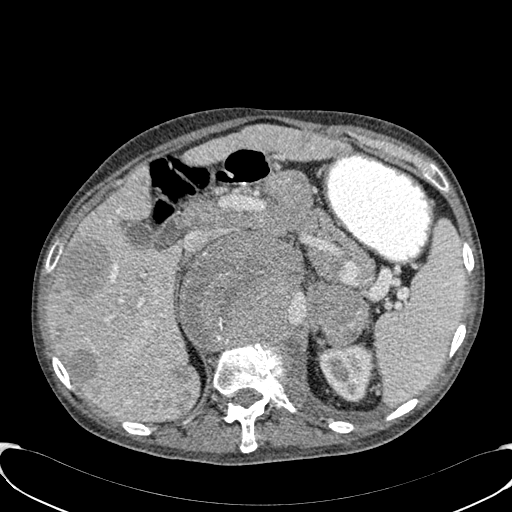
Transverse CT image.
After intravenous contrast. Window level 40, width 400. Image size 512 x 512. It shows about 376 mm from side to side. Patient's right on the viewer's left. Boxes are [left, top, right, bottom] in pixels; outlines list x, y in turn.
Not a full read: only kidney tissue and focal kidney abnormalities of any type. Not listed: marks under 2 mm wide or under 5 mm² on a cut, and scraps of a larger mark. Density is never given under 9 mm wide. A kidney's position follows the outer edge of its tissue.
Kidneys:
The right kidney is not seen on this cut. Left kidney tissue: outline [350, 346, 362, 348, 371, 356, 371, 368, 366, 393, 357, 402, 343, 398, 330, 385, 321, 366, 321, 356, 324, 352, 328, 350, 341, 350]; the slice crosses its upper pole.
The left kidney shows no marked abnormality here.